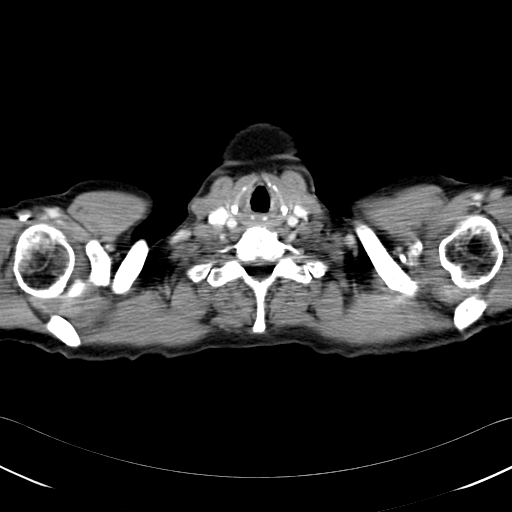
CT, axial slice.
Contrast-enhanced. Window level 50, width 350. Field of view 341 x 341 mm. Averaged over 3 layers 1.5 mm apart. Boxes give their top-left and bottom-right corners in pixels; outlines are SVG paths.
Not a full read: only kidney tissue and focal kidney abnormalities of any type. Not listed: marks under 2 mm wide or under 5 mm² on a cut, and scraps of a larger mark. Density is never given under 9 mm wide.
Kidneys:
No kidney is on this slice, which lies roughly 24 cm above the level of the kidneys.